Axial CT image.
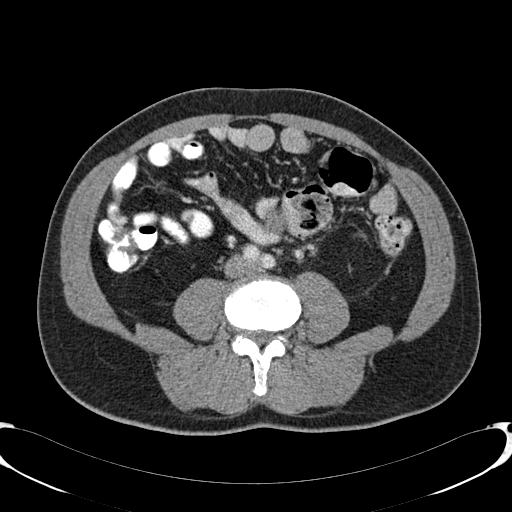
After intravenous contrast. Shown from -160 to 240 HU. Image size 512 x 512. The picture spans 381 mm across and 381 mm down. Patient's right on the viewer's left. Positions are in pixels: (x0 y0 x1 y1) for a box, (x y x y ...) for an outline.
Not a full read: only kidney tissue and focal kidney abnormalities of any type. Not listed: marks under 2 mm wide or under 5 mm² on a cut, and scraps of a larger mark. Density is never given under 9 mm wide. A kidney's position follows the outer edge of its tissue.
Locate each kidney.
The slice lies below the level of the kidneys, by less than 3 cm; no kidney tissue is cut.
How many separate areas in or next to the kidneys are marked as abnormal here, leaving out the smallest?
None.